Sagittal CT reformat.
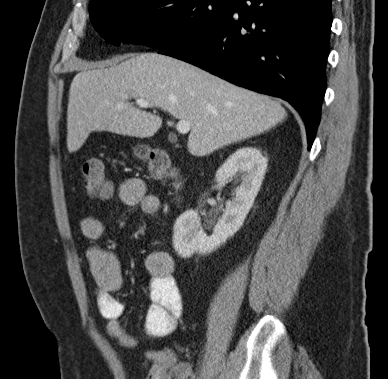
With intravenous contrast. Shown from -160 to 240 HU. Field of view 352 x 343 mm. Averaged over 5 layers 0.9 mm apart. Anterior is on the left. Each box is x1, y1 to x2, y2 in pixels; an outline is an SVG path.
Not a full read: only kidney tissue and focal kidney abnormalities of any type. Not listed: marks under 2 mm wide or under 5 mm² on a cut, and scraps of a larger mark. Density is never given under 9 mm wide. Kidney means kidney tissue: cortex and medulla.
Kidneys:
Right kidney tissue: outline M243 147L255 148L259 150L268 159L265 179L244 224L223 245L207 254L197 252L189 257L181 256L176 251L173 244L175 223L178 217L187 210H197V213L199 215V225L204 233L207 236H210L214 232V228L219 219L226 211L227 203L232 198L242 182V176L244 173L242 171H240L227 182L221 183L218 182L215 178L216 171L234 152L239 148Z.
No focal lesion is recorded in the right kidney on this cut.